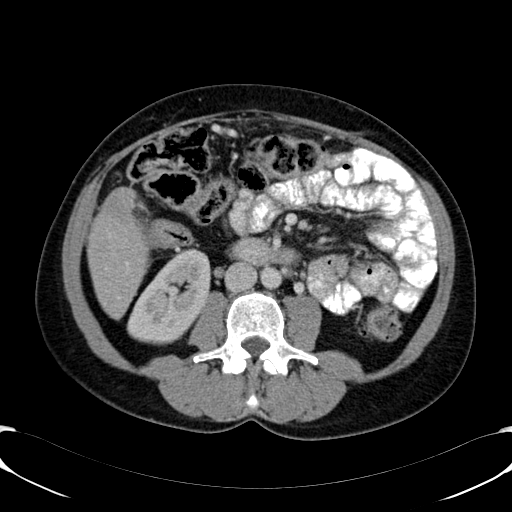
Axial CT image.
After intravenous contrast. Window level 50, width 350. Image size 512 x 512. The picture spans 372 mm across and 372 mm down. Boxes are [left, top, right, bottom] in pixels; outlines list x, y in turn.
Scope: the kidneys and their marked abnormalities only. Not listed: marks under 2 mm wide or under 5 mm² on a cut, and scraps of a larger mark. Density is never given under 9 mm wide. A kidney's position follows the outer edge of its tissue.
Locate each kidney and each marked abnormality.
Right kidney [126, 247, 213, 346], at the level of its lower pole. The left kidney is not seen on this cut.
No focal lesion is recorded in the right kidney on this cut.